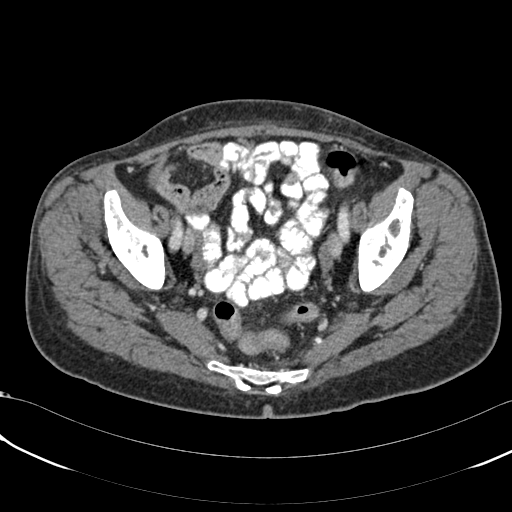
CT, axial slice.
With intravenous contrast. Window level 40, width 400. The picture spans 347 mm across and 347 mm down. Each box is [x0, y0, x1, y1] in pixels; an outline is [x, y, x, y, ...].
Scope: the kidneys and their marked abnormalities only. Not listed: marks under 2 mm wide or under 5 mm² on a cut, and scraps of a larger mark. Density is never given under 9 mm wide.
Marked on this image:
This slice is about 10 cm below the level of the kidneys and shows no kidney.